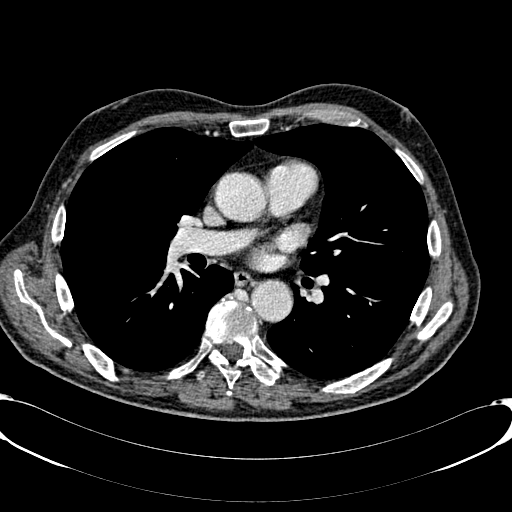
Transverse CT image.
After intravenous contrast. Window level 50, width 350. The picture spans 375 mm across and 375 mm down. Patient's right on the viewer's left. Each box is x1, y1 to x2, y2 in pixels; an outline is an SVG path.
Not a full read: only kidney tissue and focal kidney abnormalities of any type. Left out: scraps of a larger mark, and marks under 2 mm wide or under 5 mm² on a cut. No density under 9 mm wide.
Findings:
No kidney is on this slice, which lies about 14 cm above the level of the kidneys.